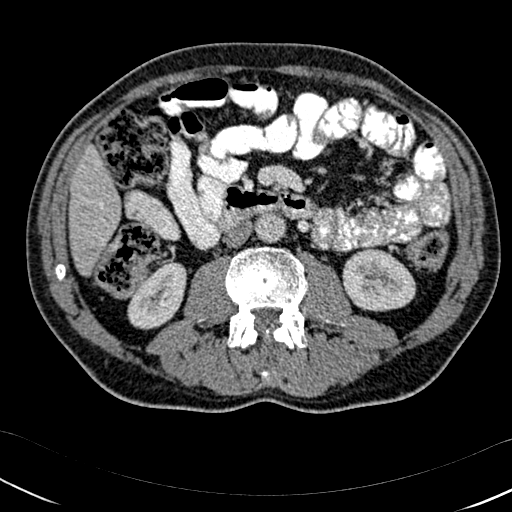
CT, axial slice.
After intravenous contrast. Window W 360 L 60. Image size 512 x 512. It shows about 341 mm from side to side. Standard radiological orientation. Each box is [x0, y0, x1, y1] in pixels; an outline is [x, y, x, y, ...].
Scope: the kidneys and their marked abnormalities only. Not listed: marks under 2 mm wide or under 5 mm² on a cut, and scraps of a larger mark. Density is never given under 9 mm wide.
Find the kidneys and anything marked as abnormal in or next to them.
Right kidney [127, 261, 188, 329], at the level of its lower pole. The left renal parenchyma is at [342, 247, 418, 313], cut through its lower pole.
No focal abnormality is marked in either kidney on this image.